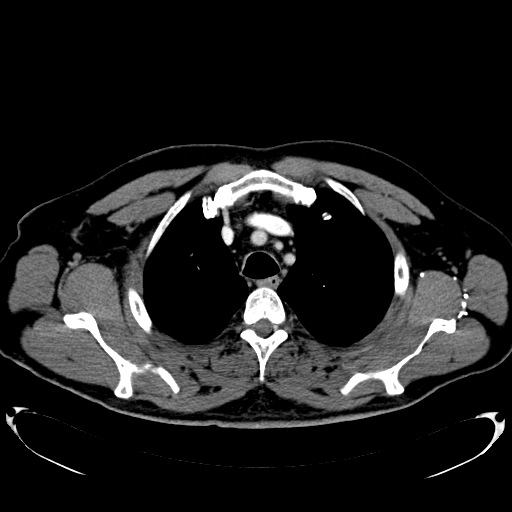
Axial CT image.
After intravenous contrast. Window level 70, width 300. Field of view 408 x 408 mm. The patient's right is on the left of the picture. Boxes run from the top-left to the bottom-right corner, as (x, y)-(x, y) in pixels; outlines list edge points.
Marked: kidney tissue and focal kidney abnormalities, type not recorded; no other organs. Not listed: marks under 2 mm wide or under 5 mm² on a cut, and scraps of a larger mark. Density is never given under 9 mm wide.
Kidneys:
This slice is roughly 26 cm above the level of the kidneys and shows no kidney.